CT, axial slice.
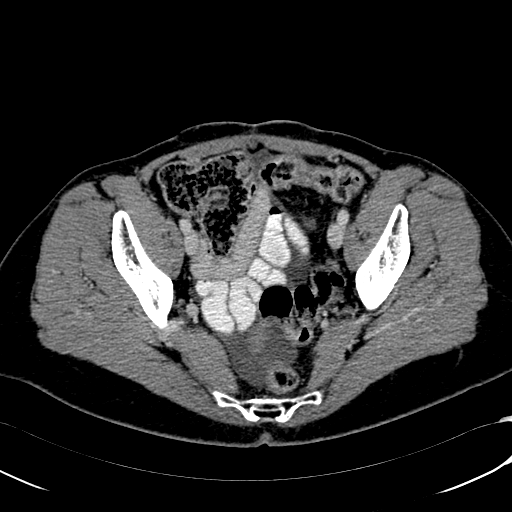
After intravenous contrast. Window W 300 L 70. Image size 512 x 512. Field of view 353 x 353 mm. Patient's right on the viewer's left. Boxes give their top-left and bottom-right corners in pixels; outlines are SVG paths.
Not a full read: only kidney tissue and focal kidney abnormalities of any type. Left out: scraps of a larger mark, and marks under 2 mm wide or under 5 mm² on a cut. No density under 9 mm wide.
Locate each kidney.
No kidney is on this slice, which lies roughly 12 cm below the level of the kidneys.
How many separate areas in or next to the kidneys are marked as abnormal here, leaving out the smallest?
None.